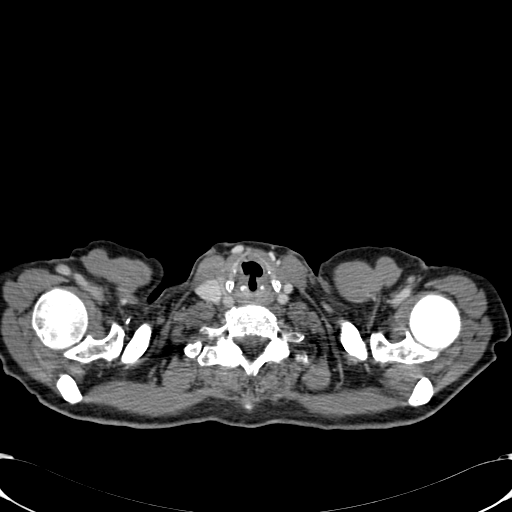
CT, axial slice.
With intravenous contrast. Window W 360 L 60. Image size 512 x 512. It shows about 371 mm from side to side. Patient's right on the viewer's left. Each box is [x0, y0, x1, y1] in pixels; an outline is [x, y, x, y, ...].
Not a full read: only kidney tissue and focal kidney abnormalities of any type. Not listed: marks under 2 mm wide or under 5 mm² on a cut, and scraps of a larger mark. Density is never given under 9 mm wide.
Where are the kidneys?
No kidney is on this slice, which lies roughly 30 cm above the level of the kidneys.
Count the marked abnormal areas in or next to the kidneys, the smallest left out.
None.